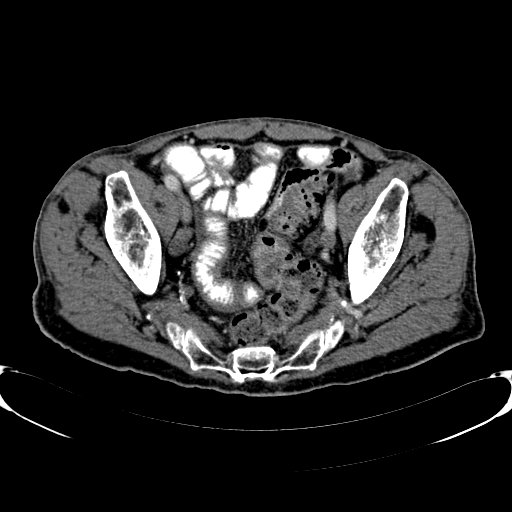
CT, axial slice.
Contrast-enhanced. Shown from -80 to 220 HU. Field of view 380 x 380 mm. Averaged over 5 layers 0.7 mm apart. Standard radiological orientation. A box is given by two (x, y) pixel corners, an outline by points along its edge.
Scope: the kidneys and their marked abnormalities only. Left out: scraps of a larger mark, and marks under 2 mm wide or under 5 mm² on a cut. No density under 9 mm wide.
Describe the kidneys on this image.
This slice is roughly 15 cm below the level of the kidneys and shows no kidney.